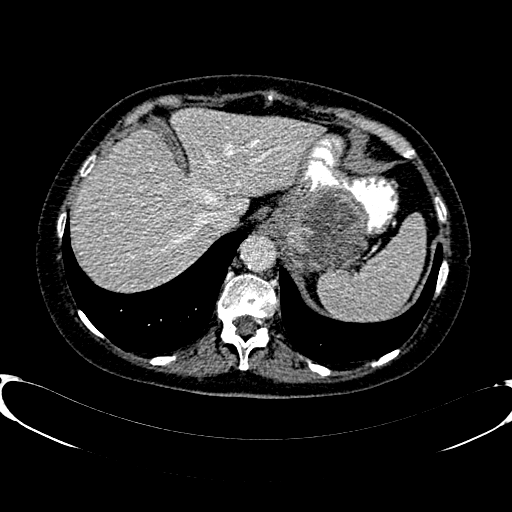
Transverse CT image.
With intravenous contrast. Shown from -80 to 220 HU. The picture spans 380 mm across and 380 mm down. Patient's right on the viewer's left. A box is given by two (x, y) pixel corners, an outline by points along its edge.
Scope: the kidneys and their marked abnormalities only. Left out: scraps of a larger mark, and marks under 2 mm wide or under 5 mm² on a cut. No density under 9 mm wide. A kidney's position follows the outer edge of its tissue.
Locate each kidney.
No kidney is on this slice, which lies roughly 6 cm above the level of the kidney.
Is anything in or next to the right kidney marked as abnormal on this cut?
No.
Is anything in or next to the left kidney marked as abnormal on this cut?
No.